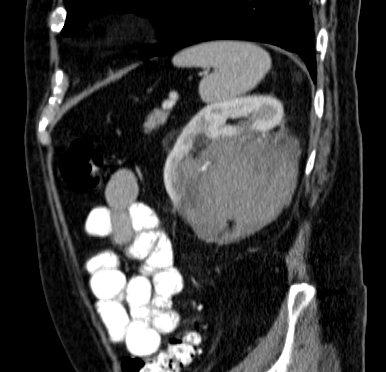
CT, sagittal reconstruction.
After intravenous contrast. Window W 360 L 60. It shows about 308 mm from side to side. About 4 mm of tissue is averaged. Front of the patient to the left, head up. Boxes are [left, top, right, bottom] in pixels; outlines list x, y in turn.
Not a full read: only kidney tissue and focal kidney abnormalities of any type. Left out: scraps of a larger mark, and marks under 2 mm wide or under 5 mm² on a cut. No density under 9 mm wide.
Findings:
Left kidney tissue: outline [248, 95, 272, 95, 281, 102, 282, 124, 280, 131, 238, 131, 235, 132, 233, 136, 228, 138, 204, 141, 203, 141, 205, 143, 205, 148, 201, 154, 198, 155, 195, 152, 192, 155, 192, 156, 194, 158, 197, 158, 196, 160, 199, 162, 197, 165, 192, 165, 190, 166, 197, 168, 195, 171, 185, 171, 177, 175, 179, 176, 182, 187, 178, 188, 175, 193, 176, 196, 179, 198, 177, 202, 179, 206, 173, 206, 164, 182, 164, 167, 169, 153, 180, 133, 194, 116, 209, 105, 222, 101, 229, 101, 234, 98].
The left kidney has a focal lesion of 11.1 x 8.4 cm, outline [237, 131, 280, 131, 285, 132, 288, 135, 297, 139, 300, 147, 297, 184, 289, 204, 278, 216, 259, 231, 255, 231, 251, 235, 246, 235, 240, 240, 226, 244, 218, 244, 216, 242, 205, 242, 195, 234, 195, 230, 183, 219, 175, 207, 179, 205, 177, 201, 179, 199, 176, 197, 175, 192, 177, 188, 180, 188, 182, 186, 179, 177, 177, 176, 184, 171, 194, 171, 196, 169, 202, 168, 201, 167, 190, 167, 203, 163, 196, 161, 205, 147, 205, 144, 203, 141, 227, 138, 232, 136, 233, 133]; attenuation near 55 HU.